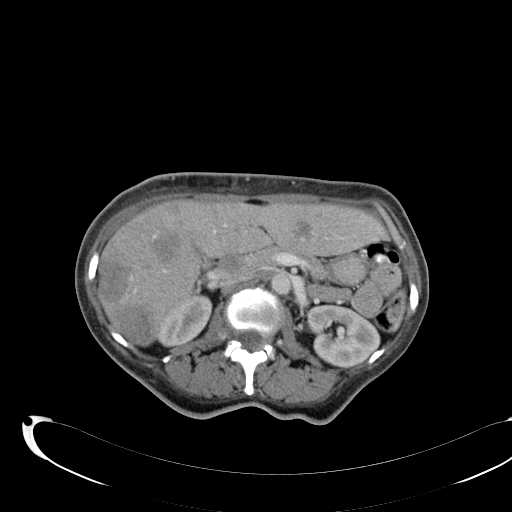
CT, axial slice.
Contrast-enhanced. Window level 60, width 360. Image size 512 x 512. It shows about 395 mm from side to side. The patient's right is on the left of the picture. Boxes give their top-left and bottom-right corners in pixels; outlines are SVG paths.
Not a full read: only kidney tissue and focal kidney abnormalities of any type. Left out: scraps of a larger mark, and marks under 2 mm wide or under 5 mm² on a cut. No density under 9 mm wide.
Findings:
Right kidney x1=158 y1=296 x2=212 y2=348, cut through its upper third. Left kidney x1=307 y1=303 x2=382 y2=368.
No lesion is recorded in either kidney on this cut.